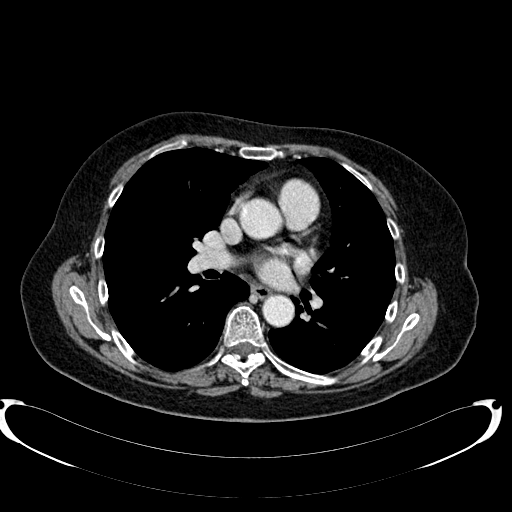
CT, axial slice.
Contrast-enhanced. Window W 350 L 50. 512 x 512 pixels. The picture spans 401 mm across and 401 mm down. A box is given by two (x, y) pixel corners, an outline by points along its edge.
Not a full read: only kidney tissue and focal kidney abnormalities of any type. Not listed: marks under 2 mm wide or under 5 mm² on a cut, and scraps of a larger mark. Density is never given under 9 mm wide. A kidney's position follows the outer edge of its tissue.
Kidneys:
The slice lies above the level of the kidneys, by roughly 12 cm; no kidney tissue is cut.